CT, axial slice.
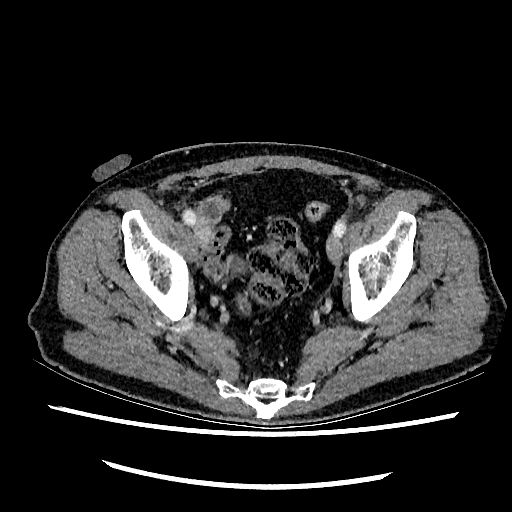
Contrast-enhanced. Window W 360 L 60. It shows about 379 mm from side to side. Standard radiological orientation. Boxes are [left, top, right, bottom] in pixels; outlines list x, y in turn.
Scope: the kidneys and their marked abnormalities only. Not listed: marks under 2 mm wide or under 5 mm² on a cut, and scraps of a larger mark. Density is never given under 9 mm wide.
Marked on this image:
This slice is roughly 14 cm below the level of the kidneys and shows no kidney.